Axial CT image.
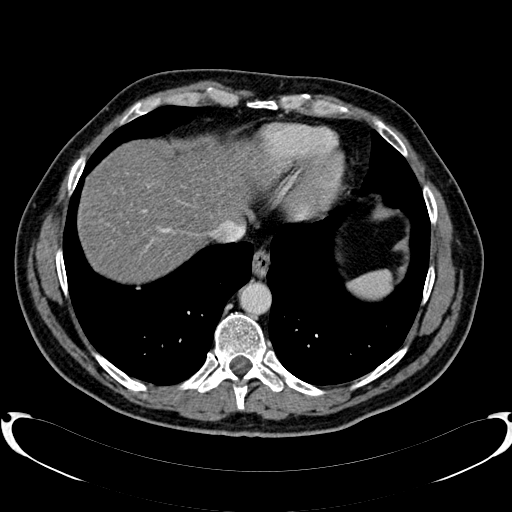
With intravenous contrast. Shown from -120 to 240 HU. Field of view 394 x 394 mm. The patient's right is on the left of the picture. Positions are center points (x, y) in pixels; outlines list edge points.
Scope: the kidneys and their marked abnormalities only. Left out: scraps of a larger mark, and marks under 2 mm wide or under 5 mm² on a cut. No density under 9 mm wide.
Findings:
The slice lies above the level of the kidneys, by about 6 cm; no kidney tissue is cut.